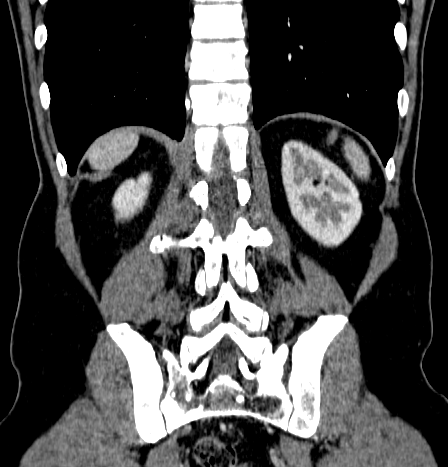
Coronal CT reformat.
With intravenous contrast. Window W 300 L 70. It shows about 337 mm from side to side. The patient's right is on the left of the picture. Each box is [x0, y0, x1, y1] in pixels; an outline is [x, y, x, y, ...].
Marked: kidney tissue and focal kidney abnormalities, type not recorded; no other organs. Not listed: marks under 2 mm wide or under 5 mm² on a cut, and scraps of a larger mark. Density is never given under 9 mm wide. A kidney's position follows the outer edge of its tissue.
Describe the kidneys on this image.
The right renal parenchyma is at [110, 170, 155, 221]. The left renal parenchyma is at [280, 138, 364, 249].
No focal lesion is recorded in either kidney on this cut.